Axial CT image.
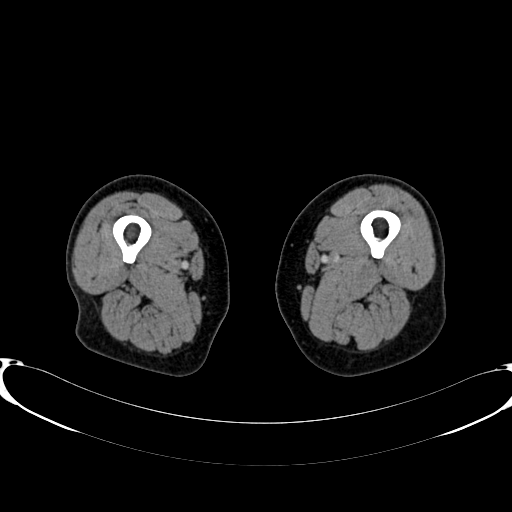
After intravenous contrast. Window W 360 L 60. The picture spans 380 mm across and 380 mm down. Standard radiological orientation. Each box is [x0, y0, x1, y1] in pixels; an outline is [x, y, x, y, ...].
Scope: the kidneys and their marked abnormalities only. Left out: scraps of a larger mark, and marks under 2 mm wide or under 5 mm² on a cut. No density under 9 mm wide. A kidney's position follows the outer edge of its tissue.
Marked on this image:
No kidney is on this slice, which lies roughly 37 cm below the level of the kidneys.